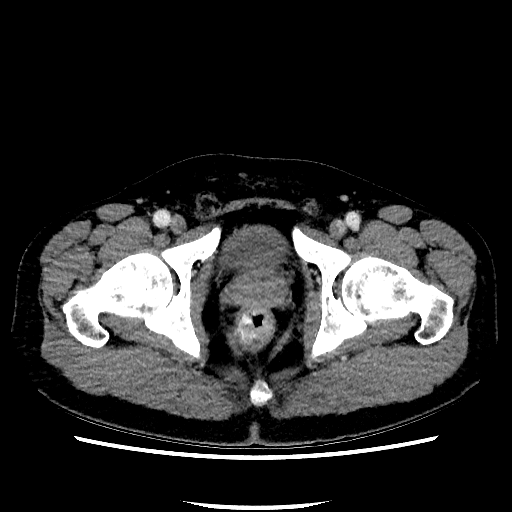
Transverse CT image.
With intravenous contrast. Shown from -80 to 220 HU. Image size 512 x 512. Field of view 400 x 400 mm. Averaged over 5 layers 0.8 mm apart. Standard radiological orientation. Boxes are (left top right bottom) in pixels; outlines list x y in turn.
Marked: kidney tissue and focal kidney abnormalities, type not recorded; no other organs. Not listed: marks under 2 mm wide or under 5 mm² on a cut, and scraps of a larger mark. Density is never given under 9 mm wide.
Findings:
No kidney is on this slice, which lies roughly 20 cm below the level of the kidneys.